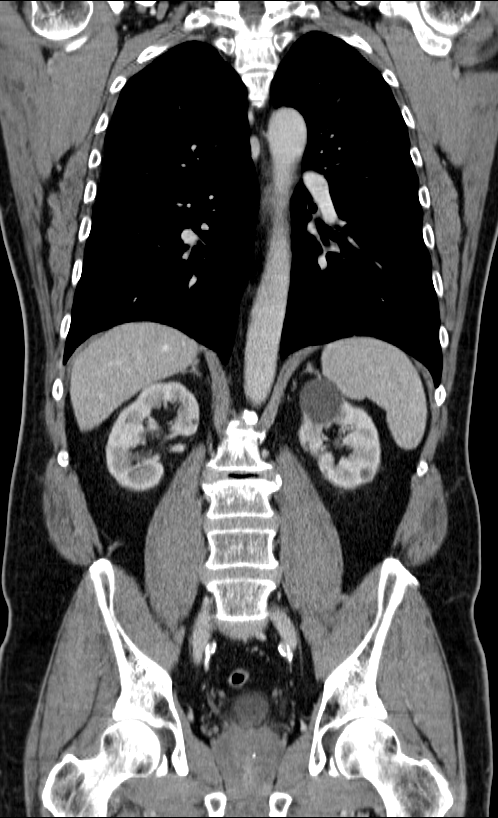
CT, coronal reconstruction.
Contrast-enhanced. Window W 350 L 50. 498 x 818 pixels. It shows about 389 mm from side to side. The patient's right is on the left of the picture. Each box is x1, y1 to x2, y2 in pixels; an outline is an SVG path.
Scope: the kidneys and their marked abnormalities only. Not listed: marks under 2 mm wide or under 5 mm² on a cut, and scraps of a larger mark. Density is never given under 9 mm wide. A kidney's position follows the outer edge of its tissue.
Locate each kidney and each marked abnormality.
Right kidney tissue: outline M173 382H179L184 385L191 392L198 403L199 418L192 420V423L198 425L197 430L192 436L183 437L175 435L173 429L177 413L176 407L173 405L164 406L152 411L143 424V430L139 435L138 444L135 447L131 448L129 451L131 454V459L134 463L142 462L145 457L156 458L162 467V475L160 481L151 488L146 490L129 489L118 482L107 468L105 450L108 445L109 435L121 412L132 403L143 390L154 384H164Z. Left kidney tissue: outline M342 396L368 414L376 427L381 447V461L376 469V474L369 467H364L361 470L360 474L362 479L365 482L349 490L335 486L325 478L327 474V470L326 469L325 472H322L318 458L309 452V446L307 444L303 446L299 439V432L304 413L308 419L315 424H328L322 432L323 446L327 451L331 453L335 461H340L350 451L349 448L345 443V437L348 435L351 430L349 428L336 426L330 423L343 409L344 403Z.
6 x 5 mm focal abnormality of the right kidney, medial part, at x1=191 y1=418 x2=200 y2=426. 37 x 32 mm focal abnormality of the left kidney, medial upper third, outline M317 378H325L330 380L336 386L344 400L342 413L330 423L325 425H316L309 421L299 401L300 392L306 382L308 380Z; mean about 5 HU, close to water in density. Focal abnormality of the left kidney, at x1=304 y1=443 x2=311 y2=449; smaller than 5 mm in this plane. The left kidney has a focal abnormality of 5 x 4 mm, medial part, at x1=323 y1=468 x2=329 y2=477. 12 x 11 mm focal abnormality of the left kidney, lateral part, at x1=359 y1=465 x2=375 y2=482; about 30 HU inside, darker than the nearby kidney tissue (about 120 HU).